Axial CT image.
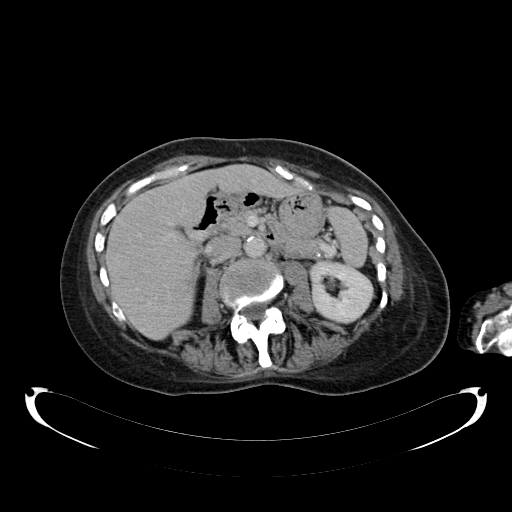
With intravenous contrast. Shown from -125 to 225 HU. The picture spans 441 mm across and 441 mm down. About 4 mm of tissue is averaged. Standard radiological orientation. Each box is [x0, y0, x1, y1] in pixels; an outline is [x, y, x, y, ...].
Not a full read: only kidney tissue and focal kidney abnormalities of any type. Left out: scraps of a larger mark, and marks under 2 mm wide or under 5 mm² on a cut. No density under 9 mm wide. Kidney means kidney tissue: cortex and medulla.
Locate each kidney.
The right kidney ends at about this level. Left kidney [308, 258, 376, 326].
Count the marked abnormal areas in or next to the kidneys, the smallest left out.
None to list on this cut.